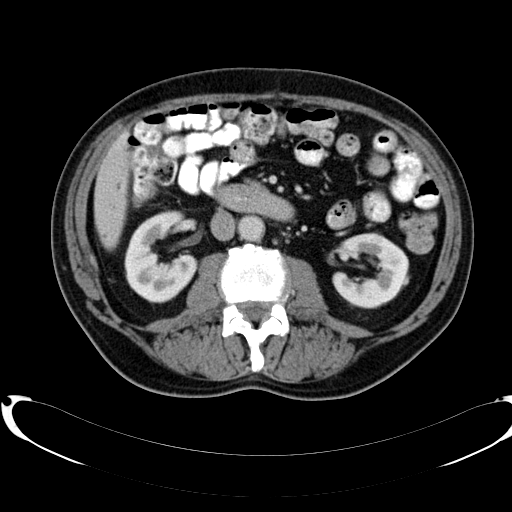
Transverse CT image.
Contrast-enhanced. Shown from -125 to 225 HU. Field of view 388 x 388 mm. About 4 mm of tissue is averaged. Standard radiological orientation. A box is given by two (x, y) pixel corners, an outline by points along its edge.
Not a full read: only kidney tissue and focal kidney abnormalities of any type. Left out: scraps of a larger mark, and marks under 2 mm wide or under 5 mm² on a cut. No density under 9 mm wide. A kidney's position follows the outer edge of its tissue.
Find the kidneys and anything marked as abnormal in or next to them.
Right kidney tissue: (123, 210)-(199, 304); the slice crosses its interpolar region. Left kidney (332, 231)-(410, 310), cut through its interpolar region.
No focal abnormality is marked in the right kidney on this image.